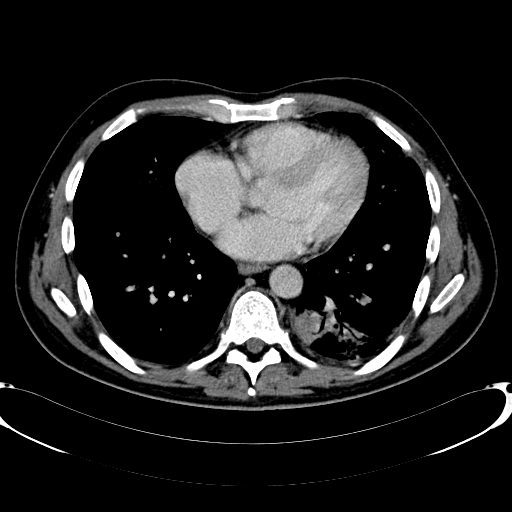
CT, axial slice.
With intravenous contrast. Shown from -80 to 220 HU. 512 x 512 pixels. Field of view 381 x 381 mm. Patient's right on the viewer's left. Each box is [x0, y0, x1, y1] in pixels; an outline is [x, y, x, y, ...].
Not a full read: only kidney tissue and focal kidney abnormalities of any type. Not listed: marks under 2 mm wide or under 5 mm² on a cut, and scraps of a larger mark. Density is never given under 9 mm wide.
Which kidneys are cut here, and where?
The slice lies above the level of the kidneys, by about 8 cm; no kidney tissue is cut.
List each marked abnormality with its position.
None.